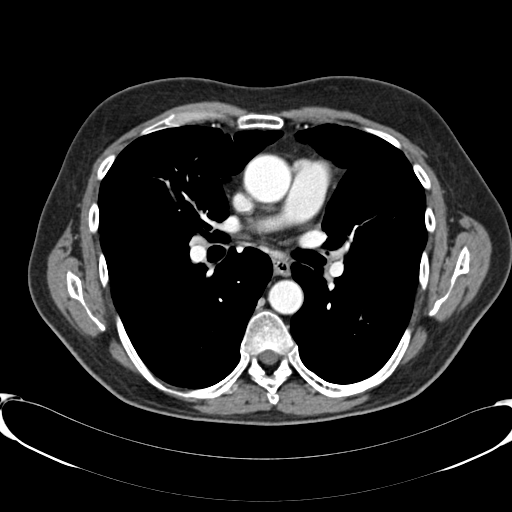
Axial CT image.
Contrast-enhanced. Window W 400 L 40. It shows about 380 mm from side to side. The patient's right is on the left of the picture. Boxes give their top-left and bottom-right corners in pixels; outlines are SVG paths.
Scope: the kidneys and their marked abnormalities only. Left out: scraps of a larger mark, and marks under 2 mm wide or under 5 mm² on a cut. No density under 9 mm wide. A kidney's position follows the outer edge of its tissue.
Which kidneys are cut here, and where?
The slice lies above the level of the kidneys, by roughly 18 cm; no kidney tissue is cut.
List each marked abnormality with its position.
None.